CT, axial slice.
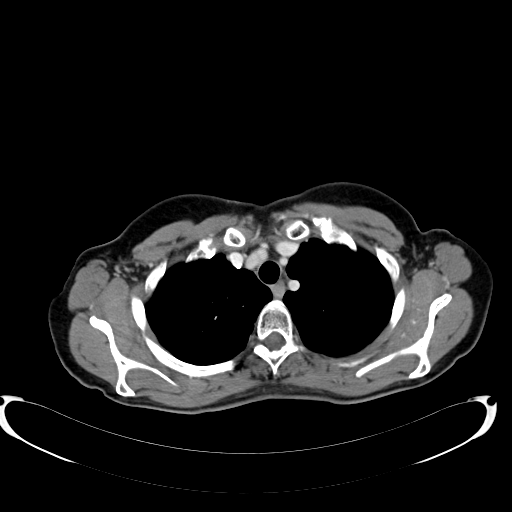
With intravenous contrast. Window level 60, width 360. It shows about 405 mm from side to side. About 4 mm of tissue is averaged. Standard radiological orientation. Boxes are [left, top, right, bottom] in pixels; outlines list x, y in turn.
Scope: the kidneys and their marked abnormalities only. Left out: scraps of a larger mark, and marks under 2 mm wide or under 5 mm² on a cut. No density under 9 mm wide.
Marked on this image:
The slice lies above the level of the kidney, by roughly 23 cm; no kidney tissue is cut.